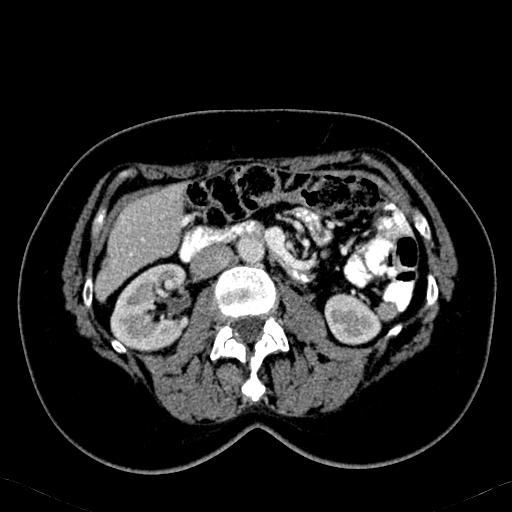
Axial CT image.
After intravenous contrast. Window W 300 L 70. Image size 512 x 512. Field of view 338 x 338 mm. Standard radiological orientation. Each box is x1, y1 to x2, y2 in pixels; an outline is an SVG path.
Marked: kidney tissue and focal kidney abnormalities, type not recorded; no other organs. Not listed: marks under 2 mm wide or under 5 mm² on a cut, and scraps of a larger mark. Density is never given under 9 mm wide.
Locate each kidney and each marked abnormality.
The right renal parenchyma is at x1=108 y1=262 x2=188 y2=353, at the level of its mid portion. The left renal parenchyma is at x1=323 y1=292 x2=383 y2=347, cut through its lower pole.
No focal abnormality is marked in either kidney on this image.